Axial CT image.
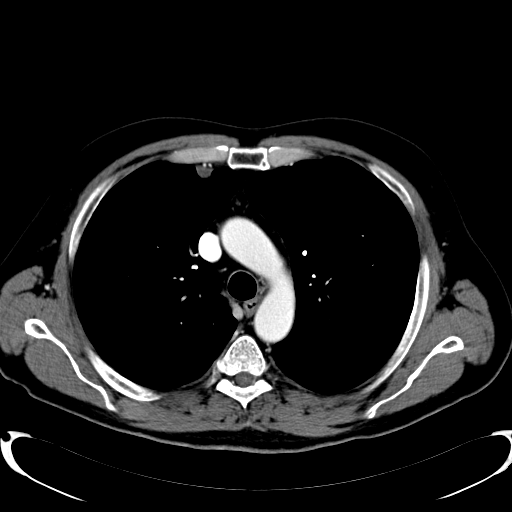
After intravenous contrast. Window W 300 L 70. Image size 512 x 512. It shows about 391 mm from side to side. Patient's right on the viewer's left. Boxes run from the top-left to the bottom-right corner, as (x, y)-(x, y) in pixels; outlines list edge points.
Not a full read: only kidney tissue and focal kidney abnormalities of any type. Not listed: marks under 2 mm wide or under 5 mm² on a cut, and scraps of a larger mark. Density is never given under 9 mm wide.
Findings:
The slice lies above the level of the kidney, by roughly 22 cm; no kidney tissue is cut.